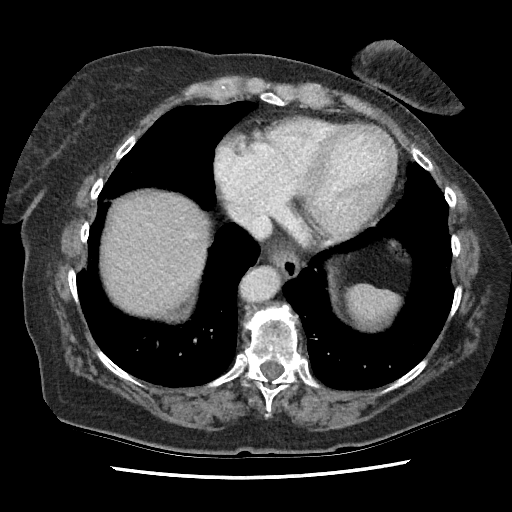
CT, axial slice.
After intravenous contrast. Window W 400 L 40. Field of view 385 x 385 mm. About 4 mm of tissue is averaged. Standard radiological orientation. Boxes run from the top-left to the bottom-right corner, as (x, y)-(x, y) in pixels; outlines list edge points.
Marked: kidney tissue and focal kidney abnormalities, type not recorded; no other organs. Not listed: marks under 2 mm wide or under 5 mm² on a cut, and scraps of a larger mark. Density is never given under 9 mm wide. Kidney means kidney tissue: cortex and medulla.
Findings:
The slice lies above the level of the kidneys, by less than 3 cm; no kidney tissue is cut.